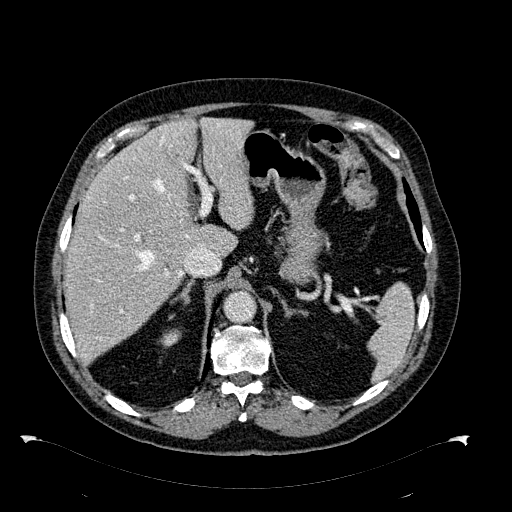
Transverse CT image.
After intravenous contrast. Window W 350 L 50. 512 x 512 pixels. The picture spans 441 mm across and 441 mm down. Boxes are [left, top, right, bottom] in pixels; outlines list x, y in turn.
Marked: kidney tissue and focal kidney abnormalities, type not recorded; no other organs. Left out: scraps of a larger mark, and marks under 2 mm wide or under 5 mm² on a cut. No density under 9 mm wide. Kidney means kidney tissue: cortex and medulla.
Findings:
Right kidney tissue: [158, 327, 183, 348]; the slice crosses its upper pole. The left kidney is not seen on this cut.
No focal abnormality is marked in the right kidney on this image.